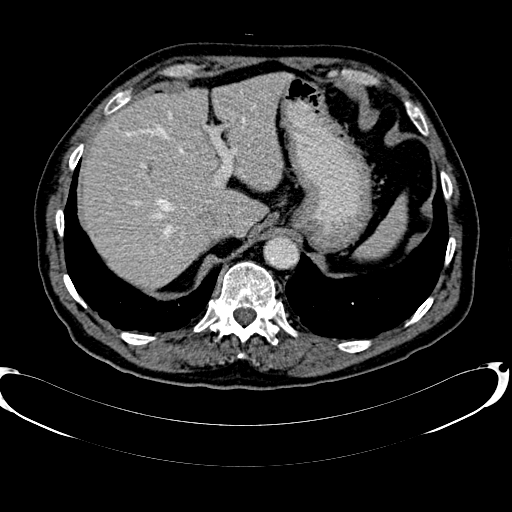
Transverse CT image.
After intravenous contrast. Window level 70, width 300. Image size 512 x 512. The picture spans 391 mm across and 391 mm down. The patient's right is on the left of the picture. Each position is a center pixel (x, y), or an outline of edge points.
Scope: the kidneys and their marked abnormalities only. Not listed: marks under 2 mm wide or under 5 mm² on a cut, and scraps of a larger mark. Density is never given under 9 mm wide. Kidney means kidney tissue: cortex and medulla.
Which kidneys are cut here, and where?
This slice is less than 3 cm above the level of the kidneys and shows no kidney.
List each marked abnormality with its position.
None.